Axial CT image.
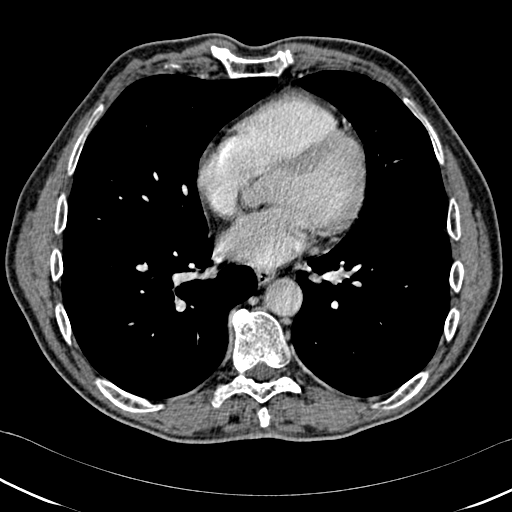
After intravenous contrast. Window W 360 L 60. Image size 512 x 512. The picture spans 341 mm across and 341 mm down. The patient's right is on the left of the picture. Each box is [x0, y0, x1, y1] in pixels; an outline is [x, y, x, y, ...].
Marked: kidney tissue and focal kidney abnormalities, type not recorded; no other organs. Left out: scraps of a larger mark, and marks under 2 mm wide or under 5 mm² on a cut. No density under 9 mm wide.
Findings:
No kidney is on this slice, which lies roughly 9 cm above the level of the kidneys.